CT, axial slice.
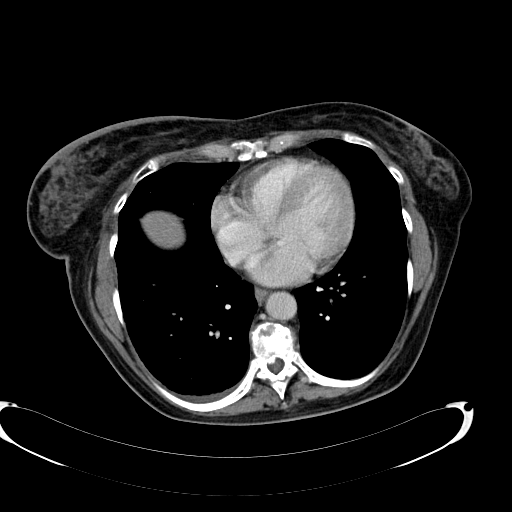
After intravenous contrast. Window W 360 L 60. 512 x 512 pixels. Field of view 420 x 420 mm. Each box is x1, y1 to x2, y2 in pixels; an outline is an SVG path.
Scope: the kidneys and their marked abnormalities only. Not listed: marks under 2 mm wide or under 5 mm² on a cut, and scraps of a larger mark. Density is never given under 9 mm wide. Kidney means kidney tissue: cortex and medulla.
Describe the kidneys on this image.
The slice lies above the level of the kidneys, by roughly 8 cm; no kidney tissue is cut.